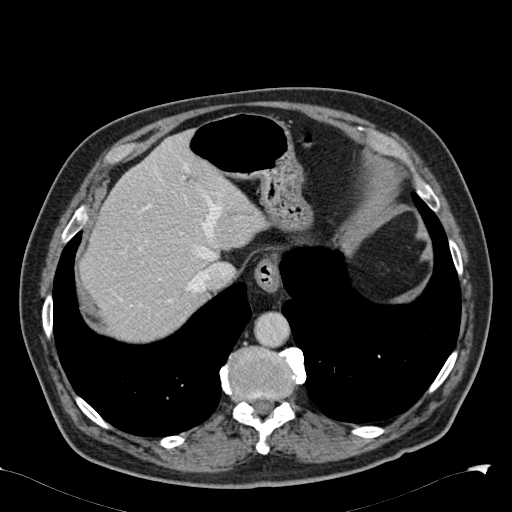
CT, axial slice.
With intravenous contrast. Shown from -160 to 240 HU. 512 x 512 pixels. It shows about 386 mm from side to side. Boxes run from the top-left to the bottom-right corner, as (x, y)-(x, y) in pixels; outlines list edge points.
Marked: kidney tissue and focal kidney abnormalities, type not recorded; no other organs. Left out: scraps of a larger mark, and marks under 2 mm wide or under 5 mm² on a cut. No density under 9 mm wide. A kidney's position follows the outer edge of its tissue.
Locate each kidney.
The slice lies above the level of the kidney, by about 6 cm; no kidney tissue is cut.
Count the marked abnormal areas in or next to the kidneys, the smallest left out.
None.